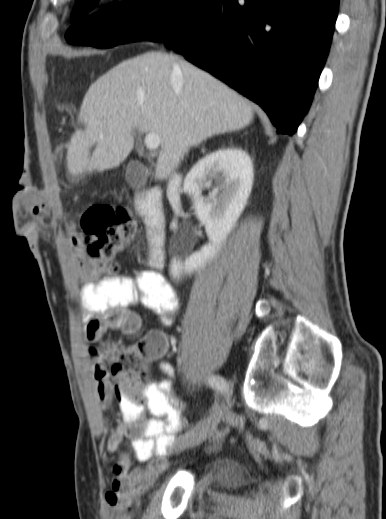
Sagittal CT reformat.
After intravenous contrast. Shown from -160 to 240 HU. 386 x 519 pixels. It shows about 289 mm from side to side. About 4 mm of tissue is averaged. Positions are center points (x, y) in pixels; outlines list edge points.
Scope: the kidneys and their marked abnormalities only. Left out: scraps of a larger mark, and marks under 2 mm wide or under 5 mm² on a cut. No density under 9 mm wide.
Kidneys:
Right kidney tissue: outline (230, 145) (241, 150) (247, 150) (249, 153) (252, 165) (252, 185) (247, 202) (237, 219) (235, 225) (216, 252) (213, 255) (211, 255) (204, 264) (196, 271) (186, 271) (179, 277) (175, 277) (172, 274) (173, 260) (179, 258) (183, 262) (189, 256) (199, 251) (209, 241) (207, 232) (196, 216) (192, 199) (184, 191) (185, 176) (192, 167) (204, 156) (222, 147) (227, 147).
No focal abnormality is marked in the right kidney on this image.